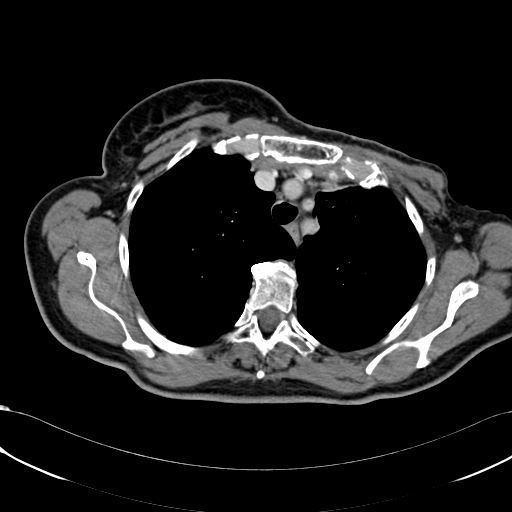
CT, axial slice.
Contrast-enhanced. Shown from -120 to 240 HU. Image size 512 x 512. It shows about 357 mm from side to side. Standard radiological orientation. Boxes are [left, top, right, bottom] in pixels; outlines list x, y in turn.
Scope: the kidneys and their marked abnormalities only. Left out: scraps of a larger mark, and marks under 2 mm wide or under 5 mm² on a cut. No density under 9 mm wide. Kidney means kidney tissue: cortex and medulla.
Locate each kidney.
This slice is about 23 cm above the level of the kidneys and shows no kidney.
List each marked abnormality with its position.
None.